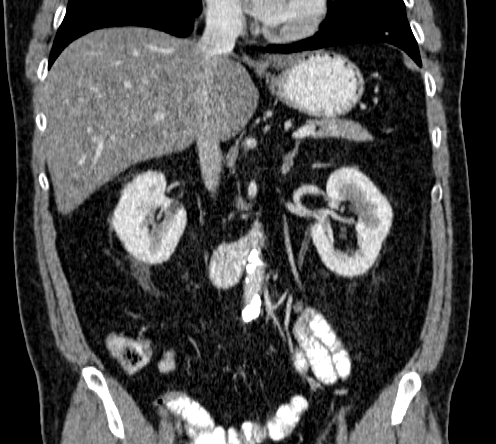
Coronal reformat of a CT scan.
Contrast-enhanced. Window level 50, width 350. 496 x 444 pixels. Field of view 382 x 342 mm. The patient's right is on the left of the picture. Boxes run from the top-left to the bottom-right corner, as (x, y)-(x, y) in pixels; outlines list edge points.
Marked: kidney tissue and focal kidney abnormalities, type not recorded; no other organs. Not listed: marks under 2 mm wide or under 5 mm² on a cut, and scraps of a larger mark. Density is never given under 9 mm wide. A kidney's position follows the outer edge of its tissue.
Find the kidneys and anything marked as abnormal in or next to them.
Right kidney tissue: outline (146, 172) (160, 172) (164, 174) (166, 177) (165, 193) (170, 199) (173, 199) (168, 208) (167, 214) (169, 216) (173, 216) (177, 214) (182, 208) (185, 208) (187, 213) (187, 222) (185, 229) (174, 249) (173, 255) (163, 263) (143, 263) (129, 255) (123, 243) (116, 235) (114, 227) (111, 221) (114, 217) (121, 192) (126, 186) (126, 184). The left renal parenchyma is at (311, 165)-(395, 277).
The right kidney has a lesion of 15 x 11 mm, medial part, at (166, 200)-(184, 217); mean about 15 HU, hypodense to the adjacent parenchyma (130 HU).
No focal abnormality is marked in the left kidney on this image.